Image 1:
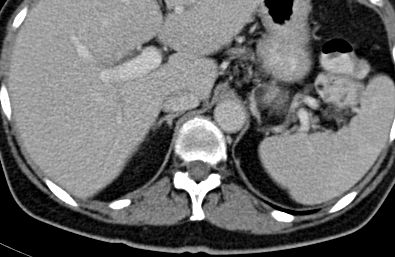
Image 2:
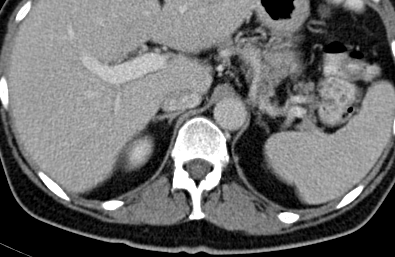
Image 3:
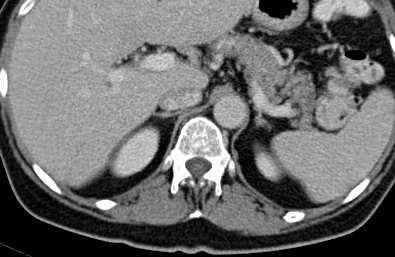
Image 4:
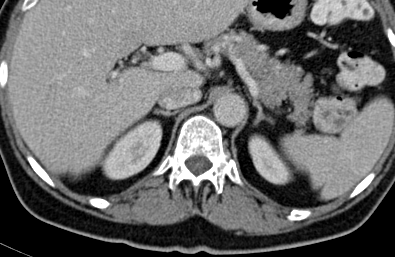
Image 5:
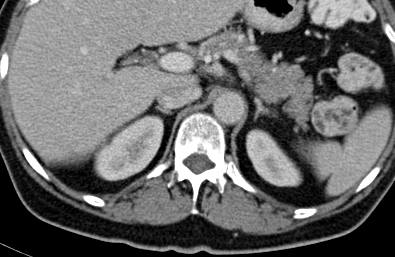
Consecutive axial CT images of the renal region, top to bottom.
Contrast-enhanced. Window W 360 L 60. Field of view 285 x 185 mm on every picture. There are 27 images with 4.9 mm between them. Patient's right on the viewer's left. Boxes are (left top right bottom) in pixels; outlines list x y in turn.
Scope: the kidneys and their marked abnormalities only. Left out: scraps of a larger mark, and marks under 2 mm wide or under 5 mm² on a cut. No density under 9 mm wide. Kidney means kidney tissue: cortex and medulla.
The right kidney comes into view on image 2. Left kidney: first seen on image 3. On image 5, right kidney (93 114 166 183) and left kidney (244 128 303 189). No focal lesion is marked on images 1 to 5.
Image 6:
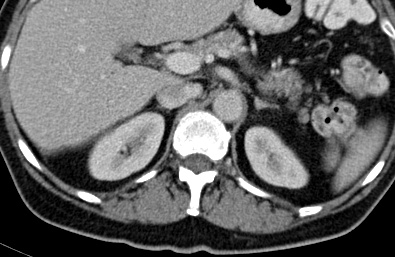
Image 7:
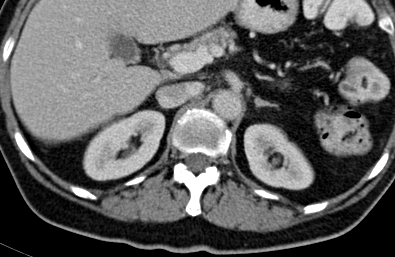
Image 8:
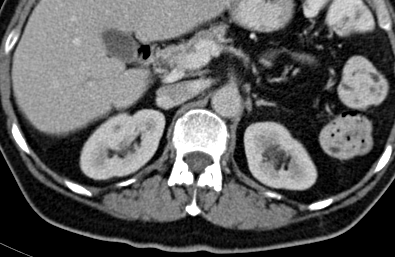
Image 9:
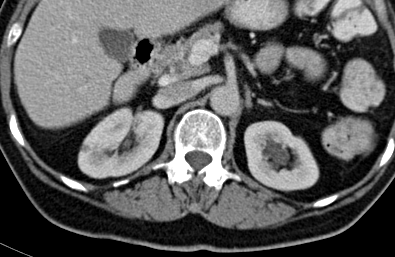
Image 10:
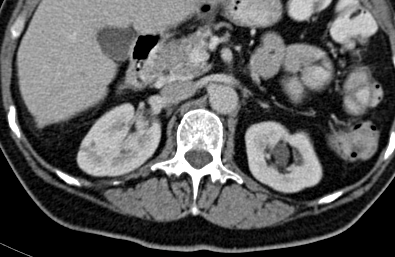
On image 7, right kidney (82 108 167 183) and left kidney (242 122 316 192). 12 x 6 mm focal lesion of the right kidney, lateral part, at the junction of the mid portion and upper pole, on images 9 to 10, widest on image 9 at (82 143 91 152).
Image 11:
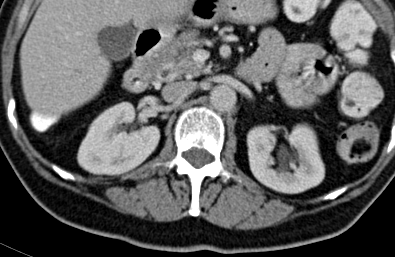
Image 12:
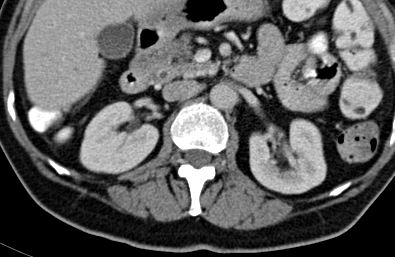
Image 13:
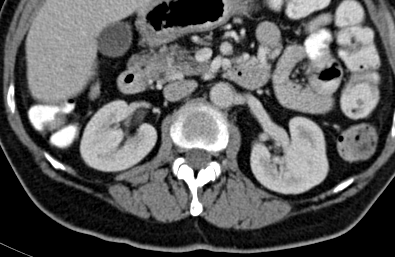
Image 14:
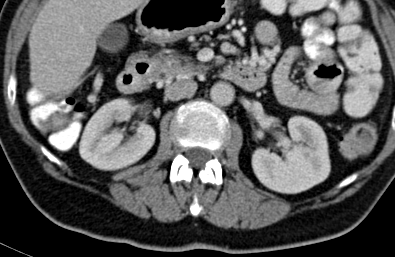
Image 13: right kidney (78 98 159 174) and left kidney (248 115 331 197).
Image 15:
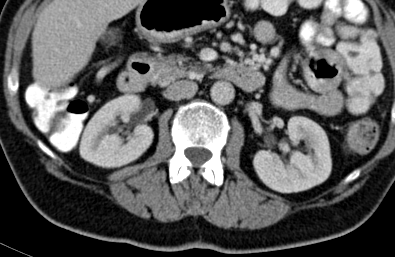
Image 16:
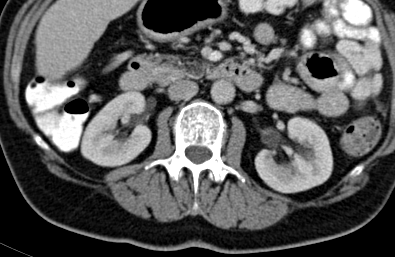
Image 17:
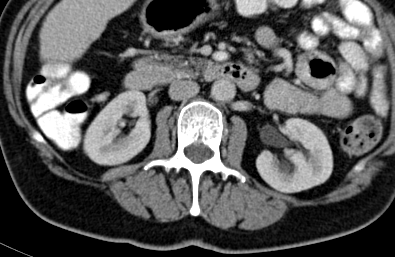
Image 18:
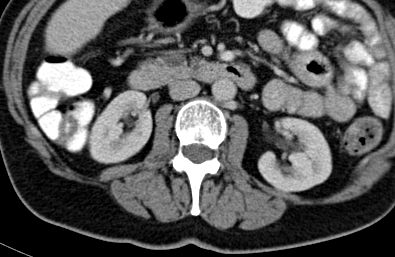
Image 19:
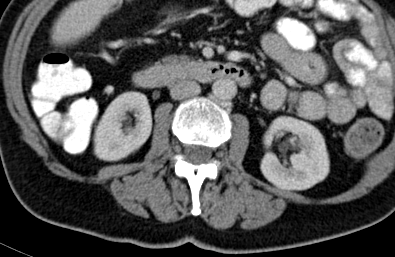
On image 19, right kidney (92 90 154 163) and left kidney (259 114 332 193). 6 x 4 mm focal lesion of the left kidney, medial mid portion, on image 16 at (264 152 271 161).
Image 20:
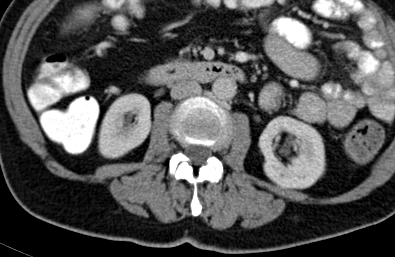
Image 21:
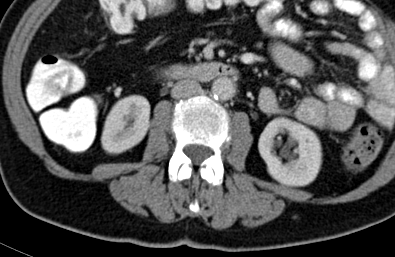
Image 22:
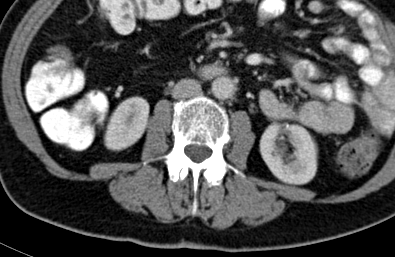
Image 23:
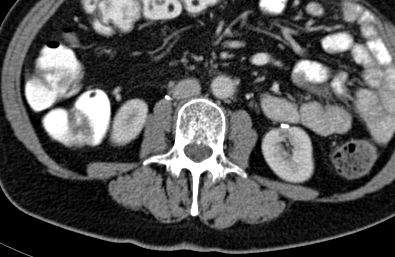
On image 21, right kidney (100 93 153 156) and left kidney (256 115 324 189). Focal lesion of the left kidney, anterior lower pole, 6 x 6 mm, on images 22 to 23, widest on image 22 at (278 123 288 134).
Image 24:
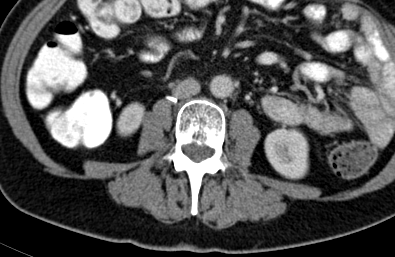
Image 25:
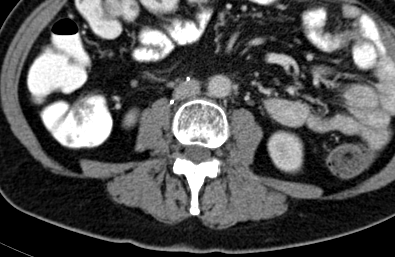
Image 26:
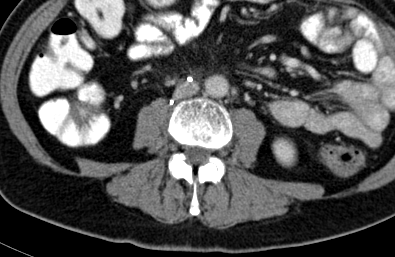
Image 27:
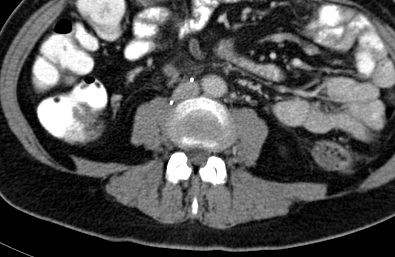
On image 24, right kidney (115 101 146 139) and left kidney (262 127 311 181). Images 24 to 27: no focal lesion recorded. Right kidney: last seen on image 25. Left kidney: last seen on image 26.
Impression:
The right kidney measures about 12 cm from pole to pole (tissue volume about 160 mL), with one marked focal lesion seen on these images.
Left kidney: about 12 cm long, about 160 mL of kidney tissue, two marked focal lesions seen on these images.